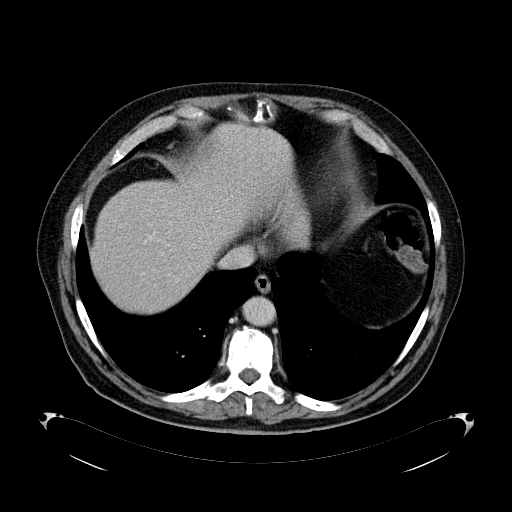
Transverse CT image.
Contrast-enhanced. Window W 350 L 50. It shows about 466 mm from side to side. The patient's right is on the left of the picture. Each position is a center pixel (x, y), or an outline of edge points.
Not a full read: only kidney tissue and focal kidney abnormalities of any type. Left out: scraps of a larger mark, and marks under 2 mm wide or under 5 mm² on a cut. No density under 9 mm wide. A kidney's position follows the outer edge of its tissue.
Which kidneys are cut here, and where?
The slice lies above the level of the kidneys, by roughly 9 cm; no kidney tissue is cut.
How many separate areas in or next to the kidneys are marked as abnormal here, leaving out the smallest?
None.